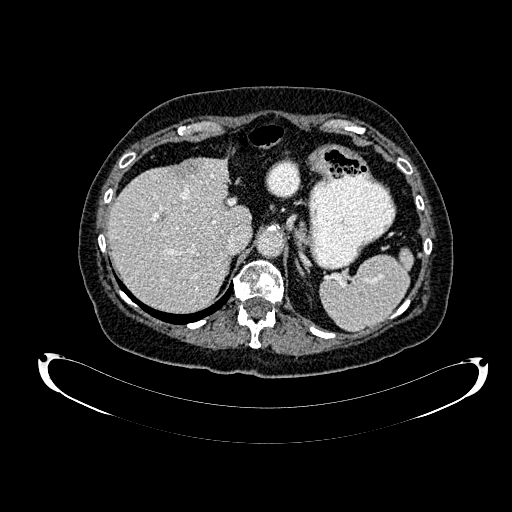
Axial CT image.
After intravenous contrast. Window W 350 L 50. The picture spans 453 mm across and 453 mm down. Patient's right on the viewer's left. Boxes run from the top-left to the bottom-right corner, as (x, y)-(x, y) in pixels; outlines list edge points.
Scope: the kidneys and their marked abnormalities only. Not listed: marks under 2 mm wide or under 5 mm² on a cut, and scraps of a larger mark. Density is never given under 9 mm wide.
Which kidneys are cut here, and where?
This slice is less than 3 cm above the level of the kidneys and shows no kidney.
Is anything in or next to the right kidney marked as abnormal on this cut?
No.
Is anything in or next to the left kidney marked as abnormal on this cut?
No.